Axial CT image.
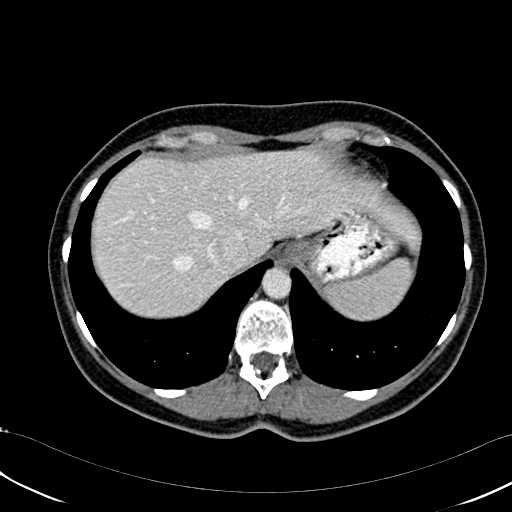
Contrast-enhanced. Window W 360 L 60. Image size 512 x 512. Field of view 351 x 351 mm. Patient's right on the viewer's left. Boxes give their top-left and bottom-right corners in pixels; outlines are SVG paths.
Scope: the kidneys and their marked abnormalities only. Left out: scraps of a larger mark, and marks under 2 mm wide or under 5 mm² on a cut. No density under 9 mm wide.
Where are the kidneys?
This slice is less than 3 cm above the level of the kidneys and shows no kidney.
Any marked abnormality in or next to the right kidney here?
No.
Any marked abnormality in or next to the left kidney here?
No.